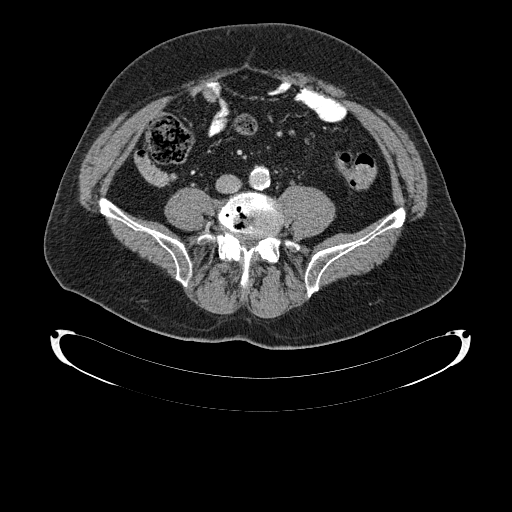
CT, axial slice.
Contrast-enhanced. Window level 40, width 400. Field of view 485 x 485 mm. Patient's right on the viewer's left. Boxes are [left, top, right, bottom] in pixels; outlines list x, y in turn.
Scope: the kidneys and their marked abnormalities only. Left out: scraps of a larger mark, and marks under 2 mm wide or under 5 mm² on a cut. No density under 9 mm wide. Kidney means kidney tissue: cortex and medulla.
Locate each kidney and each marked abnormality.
No kidney is on this slice, which lies less than 3 cm below the level of the kidneys.